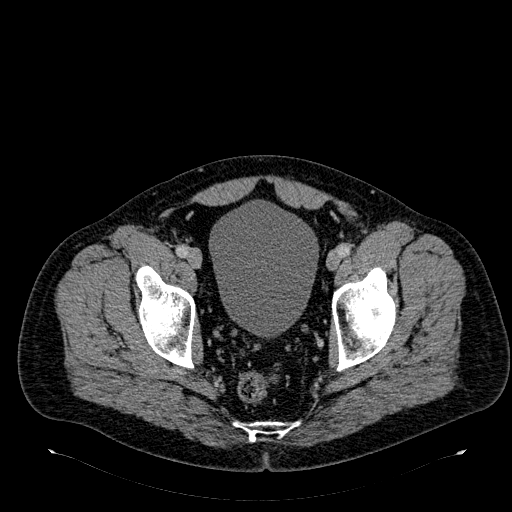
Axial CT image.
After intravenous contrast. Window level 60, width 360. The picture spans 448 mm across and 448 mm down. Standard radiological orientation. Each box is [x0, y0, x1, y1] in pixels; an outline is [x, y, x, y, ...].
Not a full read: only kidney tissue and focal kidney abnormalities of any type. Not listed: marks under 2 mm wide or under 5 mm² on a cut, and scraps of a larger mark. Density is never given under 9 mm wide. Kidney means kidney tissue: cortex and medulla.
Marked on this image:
No kidney is on this slice, which lies roughly 18 cm below the level of the kidneys.